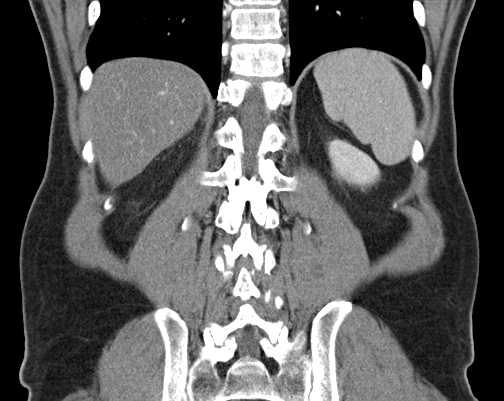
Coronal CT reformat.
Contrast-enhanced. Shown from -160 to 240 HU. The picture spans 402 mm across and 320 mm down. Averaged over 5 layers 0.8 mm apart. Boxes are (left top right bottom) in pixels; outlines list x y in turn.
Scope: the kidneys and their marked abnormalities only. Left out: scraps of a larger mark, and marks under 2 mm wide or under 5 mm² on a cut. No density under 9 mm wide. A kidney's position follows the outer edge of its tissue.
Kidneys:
The right kidney is not seen on this cut. Left kidney tissue: outline (336 138 343 139 360 149 370 157 376 164 376 169 379 172 370 185 362 188 354 184 344 178 333 166 329 148 330 144).
No lesion is recorded in the left kidney on this cut.